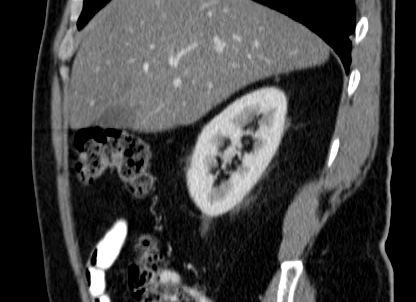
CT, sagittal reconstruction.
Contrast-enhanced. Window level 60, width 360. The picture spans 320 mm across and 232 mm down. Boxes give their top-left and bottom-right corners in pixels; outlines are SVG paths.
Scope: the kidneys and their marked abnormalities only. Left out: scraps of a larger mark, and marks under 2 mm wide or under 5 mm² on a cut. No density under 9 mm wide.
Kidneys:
Right kidney tissue: outline M265 87H275L280 89L285 93L287 101L284 132L280 146L258 182L249 190L236 208L221 216H206L198 208L192 199L188 189L187 173L195 151L198 141L197 137L207 125L208 121L236 99L254 90Z.
No lesion is recorded in the right kidney on this cut.